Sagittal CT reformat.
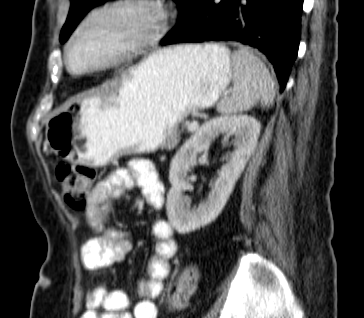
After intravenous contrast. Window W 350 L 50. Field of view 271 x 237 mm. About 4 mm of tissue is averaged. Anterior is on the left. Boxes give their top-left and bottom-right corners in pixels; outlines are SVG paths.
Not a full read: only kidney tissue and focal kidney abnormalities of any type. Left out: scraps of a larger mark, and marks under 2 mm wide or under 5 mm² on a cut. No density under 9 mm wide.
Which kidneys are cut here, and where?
Left kidney tissue: x1=164 y1=113 x2=262 y2=236.
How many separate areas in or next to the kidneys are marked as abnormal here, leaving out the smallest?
None.
No focal abnormality is marked in the left kidney on this image.